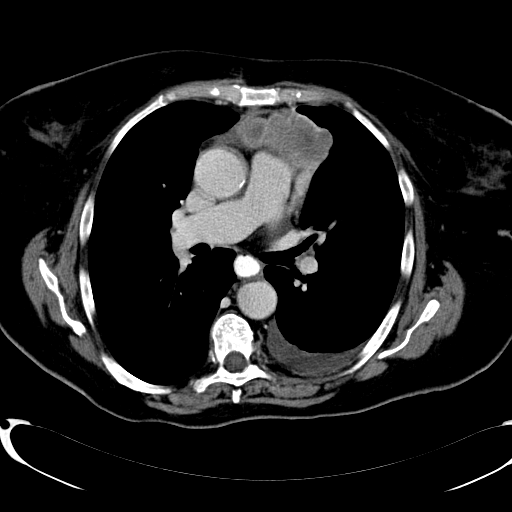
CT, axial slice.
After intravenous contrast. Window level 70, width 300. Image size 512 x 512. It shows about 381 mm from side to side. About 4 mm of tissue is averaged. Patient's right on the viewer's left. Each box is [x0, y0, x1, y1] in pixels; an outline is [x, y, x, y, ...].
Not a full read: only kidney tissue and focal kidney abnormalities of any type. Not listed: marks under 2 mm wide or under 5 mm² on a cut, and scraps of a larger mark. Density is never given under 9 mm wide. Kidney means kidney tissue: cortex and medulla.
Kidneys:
No kidney is on this slice, which lies about 13 cm above the level of the kidneys.